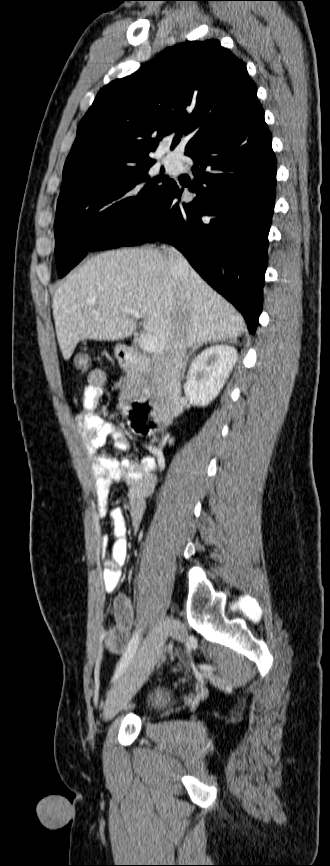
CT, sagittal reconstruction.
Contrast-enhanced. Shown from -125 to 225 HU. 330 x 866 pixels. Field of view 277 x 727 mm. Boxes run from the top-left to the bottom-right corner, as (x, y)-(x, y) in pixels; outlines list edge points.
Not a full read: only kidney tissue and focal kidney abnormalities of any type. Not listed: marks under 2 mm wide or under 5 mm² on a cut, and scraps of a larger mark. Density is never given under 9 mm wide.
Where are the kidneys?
The right renal parenchyma is at (182, 344)-(239, 407).
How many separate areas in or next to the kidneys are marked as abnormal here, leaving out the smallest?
None.
No focal abnormality is marked in the right kidney on this image.